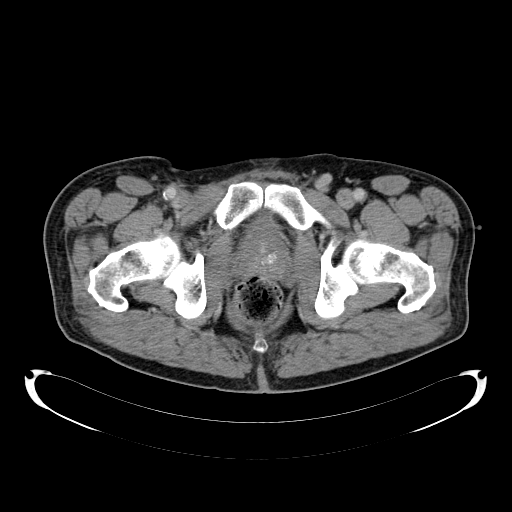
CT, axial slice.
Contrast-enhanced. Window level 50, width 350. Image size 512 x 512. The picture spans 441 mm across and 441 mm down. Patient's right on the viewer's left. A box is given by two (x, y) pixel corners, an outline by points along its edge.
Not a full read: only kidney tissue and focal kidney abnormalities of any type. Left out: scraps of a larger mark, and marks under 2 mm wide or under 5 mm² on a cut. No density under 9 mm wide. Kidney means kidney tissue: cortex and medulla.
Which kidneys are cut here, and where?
This slice is roughly 17 cm below the level of the kidneys and shows no kidney.
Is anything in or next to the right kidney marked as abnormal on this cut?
No.
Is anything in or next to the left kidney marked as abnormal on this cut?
No.